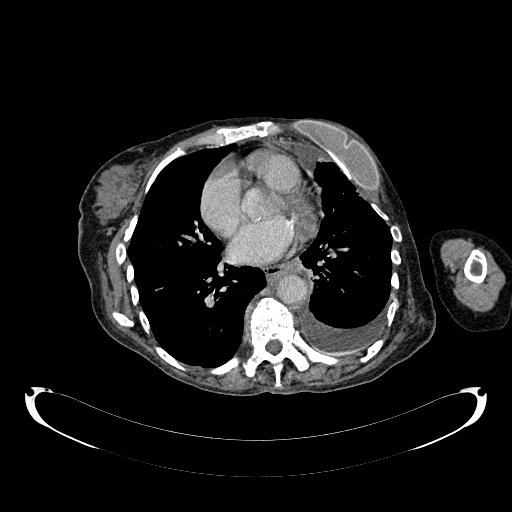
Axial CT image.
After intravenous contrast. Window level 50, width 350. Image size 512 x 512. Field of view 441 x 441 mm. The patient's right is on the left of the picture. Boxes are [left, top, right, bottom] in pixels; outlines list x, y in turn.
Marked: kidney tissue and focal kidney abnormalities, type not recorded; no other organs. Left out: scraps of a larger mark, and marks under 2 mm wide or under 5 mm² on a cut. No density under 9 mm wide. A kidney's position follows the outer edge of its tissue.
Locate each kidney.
No kidney is on this slice, which lies roughly 7 cm above the level of the kidneys.
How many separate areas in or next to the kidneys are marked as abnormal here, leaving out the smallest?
None.